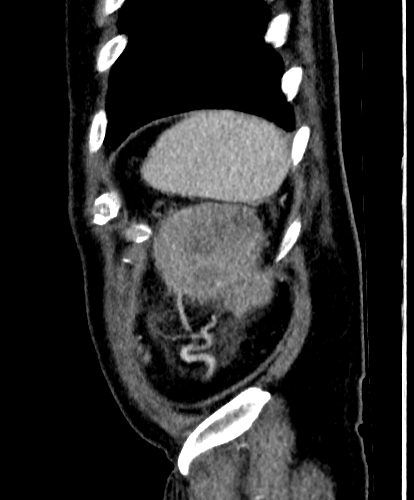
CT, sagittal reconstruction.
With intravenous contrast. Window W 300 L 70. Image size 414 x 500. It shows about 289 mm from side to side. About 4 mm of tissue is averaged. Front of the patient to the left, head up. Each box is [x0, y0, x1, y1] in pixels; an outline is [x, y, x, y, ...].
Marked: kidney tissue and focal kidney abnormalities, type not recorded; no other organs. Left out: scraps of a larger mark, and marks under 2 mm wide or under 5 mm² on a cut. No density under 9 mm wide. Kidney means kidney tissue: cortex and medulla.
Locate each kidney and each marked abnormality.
On the left, this cut meets only the focal lesion; it joins the kidney tissue on other slices.
| Finding and side | Description | Size on this cut | Attenuation | Position |
|---|---|---|---|---|
| focal lesion, left kidney | - | 89 x 81 mm | average density 65 HU | outline [200, 202, 217, 202, 252, 210, 260, 220, 263, 236, 258, 248, 265, 266, 265, 275, 267, 277, 266, 282, 270, 285, 270, 288, 267, 290, 269, 297, 260, 305, 247, 310, 242, 314, 235, 314, 224, 311, 224, 305, 221, 303, 192, 303, 178, 300, 174, 297, 162, 271, 161, 260, 156, 250, 157, 246, 161, 244, 160, 234, 166, 226, 169, 217, 177, 210, 187, 205] |